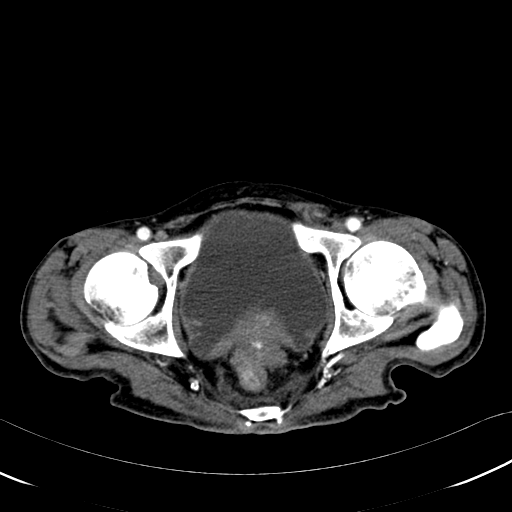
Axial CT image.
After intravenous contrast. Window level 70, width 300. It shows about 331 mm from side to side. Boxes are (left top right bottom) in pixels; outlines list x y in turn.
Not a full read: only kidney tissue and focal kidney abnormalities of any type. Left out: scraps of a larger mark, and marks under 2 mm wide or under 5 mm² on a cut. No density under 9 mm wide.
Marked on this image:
The slice lies below the level of the kidneys, by roughly 19 cm; no kidney tissue is cut.